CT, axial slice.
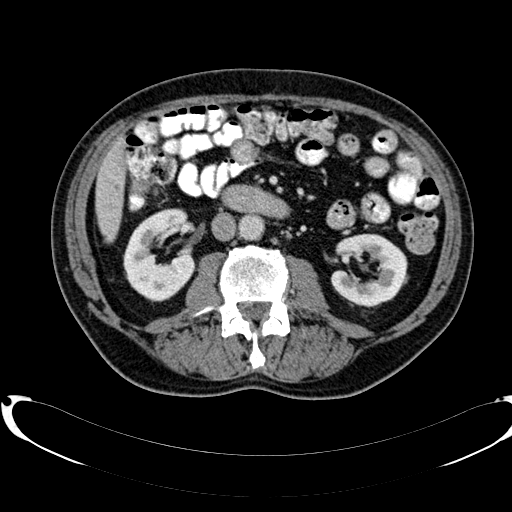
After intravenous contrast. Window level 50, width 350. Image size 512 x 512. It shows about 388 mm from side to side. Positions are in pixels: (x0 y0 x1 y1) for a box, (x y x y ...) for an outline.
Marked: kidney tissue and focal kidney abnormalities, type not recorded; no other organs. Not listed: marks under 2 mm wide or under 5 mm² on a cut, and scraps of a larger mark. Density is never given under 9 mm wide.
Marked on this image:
The right renal parenchyma is at (122 208 196 303), at the level of its mid portion. Left kidney (329 233 410 308), at the level of its mid portion.
No lesion is recorded in either kidney on this cut.